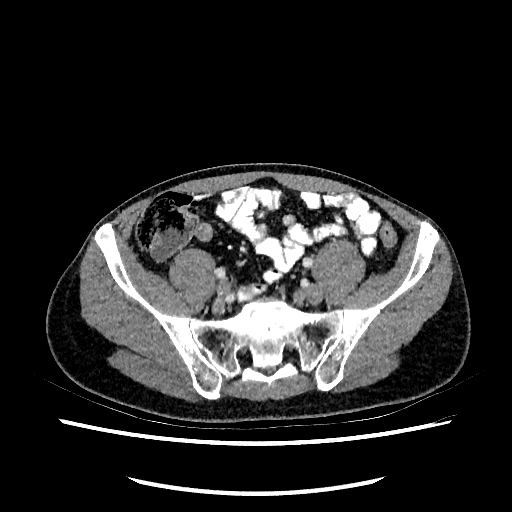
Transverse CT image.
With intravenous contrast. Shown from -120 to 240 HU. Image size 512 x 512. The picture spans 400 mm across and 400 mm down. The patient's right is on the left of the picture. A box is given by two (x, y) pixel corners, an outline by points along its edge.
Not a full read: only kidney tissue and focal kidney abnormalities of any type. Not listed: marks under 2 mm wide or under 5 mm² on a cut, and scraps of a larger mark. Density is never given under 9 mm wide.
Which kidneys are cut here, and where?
The slice lies below the level of the kidneys, by roughly 9 cm; no kidney tissue is cut.
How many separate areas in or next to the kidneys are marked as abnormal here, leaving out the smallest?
None.